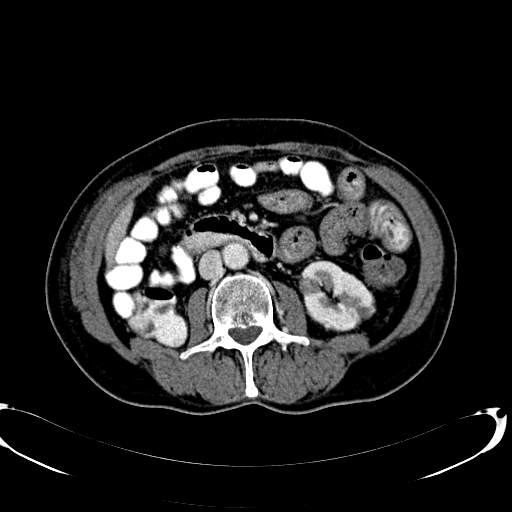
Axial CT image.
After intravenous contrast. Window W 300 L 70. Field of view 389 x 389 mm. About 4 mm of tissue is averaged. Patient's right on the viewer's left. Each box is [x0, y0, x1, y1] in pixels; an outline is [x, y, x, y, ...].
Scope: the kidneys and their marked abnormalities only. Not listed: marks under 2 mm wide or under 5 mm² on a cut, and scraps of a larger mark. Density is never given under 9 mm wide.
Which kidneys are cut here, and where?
The right kidney is not seen on this cut. Left kidney tissue: outline [320, 261, 331, 262, 339, 266, 344, 271, 357, 278, 371, 292, 375, 300, 375, 312, 370, 317, 370, 310, 367, 307, 359, 307, 357, 309, 357, 312, 359, 317, 364, 322, 347, 331, 337, 331, 325, 327, 310, 315, 305, 305, 304, 295, 316, 293, 321, 290, 328, 297, 331, 304, 335, 305, 339, 301, 339, 299, 335, 297, 331, 291, 327, 290, 324, 287, 320, 288, 319, 285, 311, 278, 302, 277, 303, 271, 311, 263], cut through its lower third.
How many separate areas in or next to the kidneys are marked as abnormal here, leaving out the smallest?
Two.
The left kidney has a lesion of 17 x 14 mm, medial part, at [298, 276, 321, 296]; mean about 70 HU, lower than the kidney tissue beside it (about 135 HU).
The left kidney has a lesion of 11 x 10 mm, posterolateral part, at [356, 306, 371, 321]; average density 35 HU, darker than the nearby kidney tissue (about 115 HU).